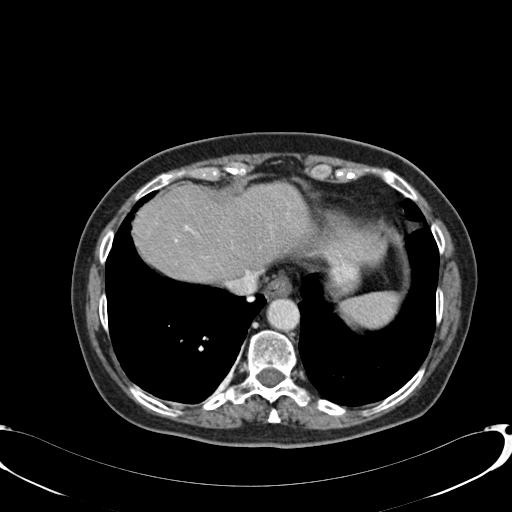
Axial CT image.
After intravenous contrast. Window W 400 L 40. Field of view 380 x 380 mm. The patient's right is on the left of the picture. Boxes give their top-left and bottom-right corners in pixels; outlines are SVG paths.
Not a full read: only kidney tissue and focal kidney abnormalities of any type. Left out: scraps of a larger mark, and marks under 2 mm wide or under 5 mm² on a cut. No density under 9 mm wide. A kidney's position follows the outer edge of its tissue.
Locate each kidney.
No kidney is on this slice, which lies roughly 5 cm above the level of the kidneys.
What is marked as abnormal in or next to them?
None.